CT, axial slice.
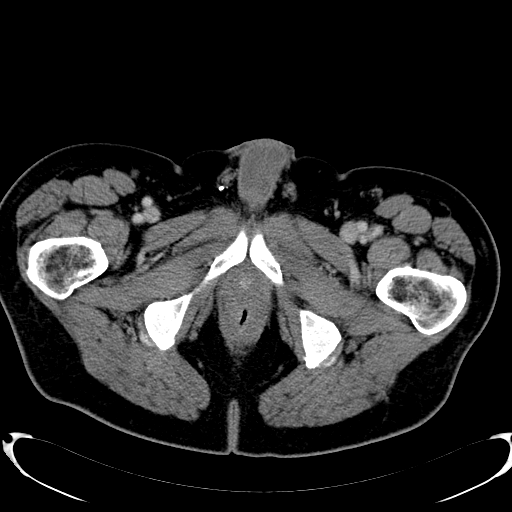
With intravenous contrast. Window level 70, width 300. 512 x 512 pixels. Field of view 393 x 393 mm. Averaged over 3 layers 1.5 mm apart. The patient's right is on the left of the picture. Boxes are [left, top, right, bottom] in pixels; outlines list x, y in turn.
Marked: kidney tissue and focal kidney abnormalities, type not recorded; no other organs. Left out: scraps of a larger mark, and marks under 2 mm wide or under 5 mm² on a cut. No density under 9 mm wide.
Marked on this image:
The slice lies below the level of the kidneys, by about 21 cm; no kidney tissue is cut.